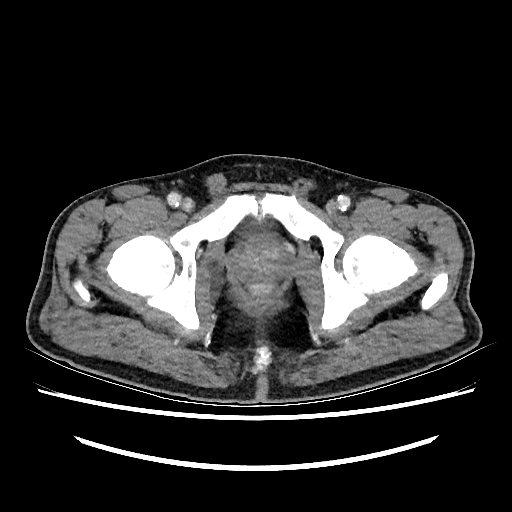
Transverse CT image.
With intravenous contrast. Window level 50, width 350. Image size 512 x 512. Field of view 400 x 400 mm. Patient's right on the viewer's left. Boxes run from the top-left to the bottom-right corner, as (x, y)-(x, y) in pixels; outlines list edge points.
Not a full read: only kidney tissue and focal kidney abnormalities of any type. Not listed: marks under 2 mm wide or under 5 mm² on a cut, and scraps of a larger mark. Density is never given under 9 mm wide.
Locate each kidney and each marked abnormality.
No kidney is on this slice, which lies about 18 cm below the level of the kidneys.